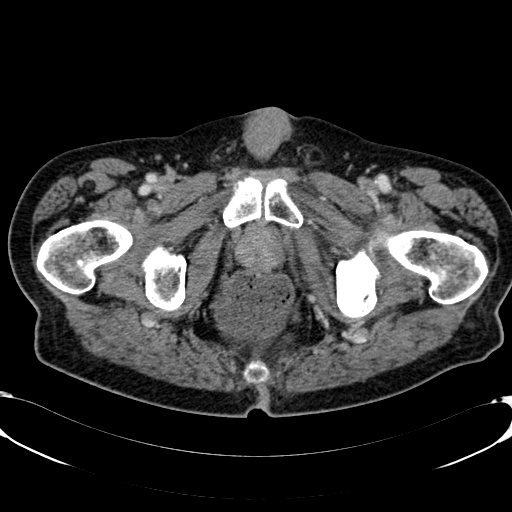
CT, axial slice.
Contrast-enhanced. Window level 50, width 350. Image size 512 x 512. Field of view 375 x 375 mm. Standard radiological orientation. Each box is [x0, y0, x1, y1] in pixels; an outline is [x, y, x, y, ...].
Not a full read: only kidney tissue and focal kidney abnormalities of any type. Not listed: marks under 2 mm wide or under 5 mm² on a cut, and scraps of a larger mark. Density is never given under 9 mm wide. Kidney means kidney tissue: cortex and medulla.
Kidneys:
No kidney is on this slice, which lies roughly 20 cm below the level of the kidneys.